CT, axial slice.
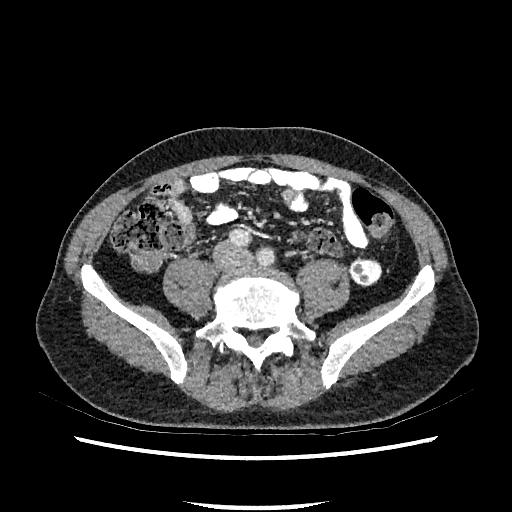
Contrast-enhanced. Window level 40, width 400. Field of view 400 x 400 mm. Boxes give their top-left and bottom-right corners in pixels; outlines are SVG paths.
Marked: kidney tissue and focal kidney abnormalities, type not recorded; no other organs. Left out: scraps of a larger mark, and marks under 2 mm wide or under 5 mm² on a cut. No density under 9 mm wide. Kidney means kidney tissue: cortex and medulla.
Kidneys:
The slice lies below the level of the kidneys, by roughly 6 cm; no kidney tissue is cut.